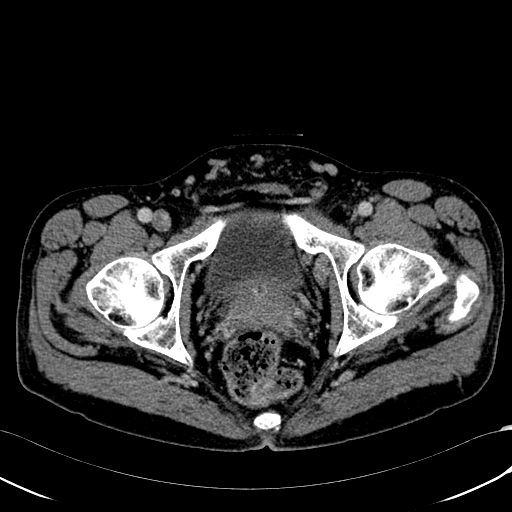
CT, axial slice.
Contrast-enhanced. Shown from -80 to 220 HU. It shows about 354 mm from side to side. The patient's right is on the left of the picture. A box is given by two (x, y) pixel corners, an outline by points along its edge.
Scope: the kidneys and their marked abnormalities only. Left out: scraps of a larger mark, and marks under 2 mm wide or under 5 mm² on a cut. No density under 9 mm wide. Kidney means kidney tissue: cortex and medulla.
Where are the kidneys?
No kidney is on this slice, which lies roughly 17 cm below the level of the kidneys.
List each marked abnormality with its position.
None.